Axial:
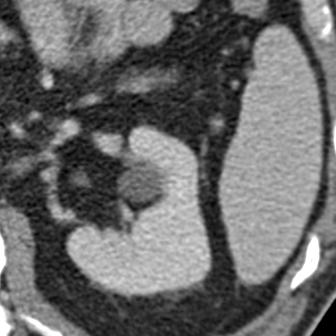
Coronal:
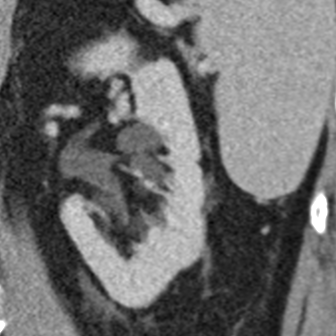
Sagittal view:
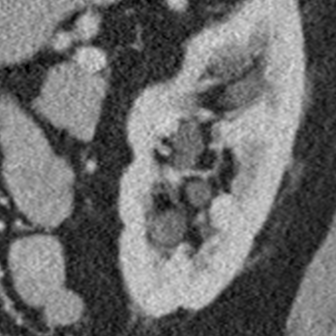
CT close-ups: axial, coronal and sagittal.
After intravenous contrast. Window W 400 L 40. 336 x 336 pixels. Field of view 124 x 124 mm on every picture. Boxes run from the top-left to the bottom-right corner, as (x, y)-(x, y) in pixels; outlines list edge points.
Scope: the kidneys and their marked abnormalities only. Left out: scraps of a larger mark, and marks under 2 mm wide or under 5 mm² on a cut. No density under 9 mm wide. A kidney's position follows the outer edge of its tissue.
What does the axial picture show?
Left kidney tissue: outline (141, 126) (148, 126) (158, 132) (162, 132) (164, 136) (181, 140) (196, 155) (196, 159) (198, 161) (198, 197) (200, 204) (200, 216) (204, 221) (206, 238) (212, 254) (212, 263) (211, 268) (206, 274) (203, 282) (195, 286) (187, 287) (184, 290) (154, 294) (125, 294) (106, 290) (104, 287) (95, 283) (79, 268) (77, 264) (74, 263) (71, 253) (67, 248) (67, 242) (71, 237) (71, 234) (83, 226) (96, 227) (98, 231) (104, 233) (130, 233) (141, 214) (153, 209) (155, 205) (160, 202) (162, 196) (160, 177) (151, 167) (148, 167) (143, 163) (134, 164) (131, 161) (128, 141) (131, 132) (135, 128), at the level of its interpolar region.
| Finding | Site and notes | Size | Density | Location |
|---|---|---|---|---|
| area marked in the renal sinus, left kidney | like every area marked in the sinus, possibly part of the collecting system rather than a lesion | - | attenuation near 5 HU, near water density, darker than the nearby kidney tissue (about 90 HU) | outline (131, 168) (137, 168) (142, 171) (150, 179) (151, 189) (145, 196) (132, 196) (124, 189) (122, 185) (122, 173) |
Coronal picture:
Left kidney tissue: outline (114, 36) (121, 36) (127, 39) (132, 44) (134, 53) (141, 62) (149, 63) (157, 60) (166, 60) (177, 70) (182, 79) (186, 96) (190, 102) (192, 116) (196, 122) (196, 129) (200, 142) (200, 167) (204, 173) (205, 181) (205, 237) (203, 244) (198, 250) (197, 257) (190, 266) (177, 274) (153, 303) (142, 310) (126, 309) (108, 295) (102, 283) (95, 276) (93, 270) (81, 257) (79, 250) (74, 244) (62, 220) (62, 207) (66, 201) (72, 196) (81, 197) (94, 206) (94, 219) (97, 227) (117, 251) (125, 258) (128, 259) (143, 244) (148, 231) (160, 220) (161, 217) (163, 194) (166, 190) (165, 178) (168, 174) (168, 168) (164, 160) (168, 153) (168, 149) (157, 134) (139, 123) (132, 91) (131, 77) (124, 72) (107, 76) (89, 76) (82, 74) (75, 66) (77, 58) (84, 51).
| Finding | Site and notes | Size | Density | Location |
|---|---|---|---|---|
| area marked in the renal sinus, left kidney | - | - | - | outline (133, 128) (151, 129) (152, 130) (151, 136) (152, 141) (151, 143) (150, 144) (125, 144) (123, 143) (121, 140) (123, 136) (124, 131) (127, 129) (132, 129) |
| area marked in the renal sinus, left kidney | - | - | - | (134, 159)-(163, 175) |
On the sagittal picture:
The left renal parenchyma is at (115, 0)-(309, 322).
| Finding | Site and notes | Size | Density | Location |
|---|---|---|---|---|
| area marked in the renal sinus, left kidney | - | - | - | outline (184, 128) (191, 128) (197, 130) (197, 141) (195, 144) (175, 144) (168, 139) (168, 136) (171, 132) |
| area marked in the renal sinus, left kidney | - | - | - | (168, 159)-(190, 172) |
| area marked in the renal sinus, left kidney | - | - | - | outline (197, 183) (207, 183) (209, 184) (211, 188) (211, 199) (209, 202) (205, 204) (194, 204) (189, 199) (188, 196) (189, 187) |
The marked area at (120, 166)-(153, 198) (axial), (119, 126)-(154, 146) (coronal) and (166, 126)-(199, 146) (sagittal) is one and the same: left renal sinus.